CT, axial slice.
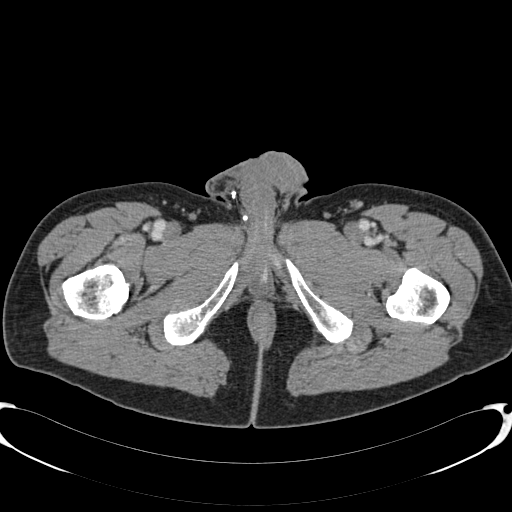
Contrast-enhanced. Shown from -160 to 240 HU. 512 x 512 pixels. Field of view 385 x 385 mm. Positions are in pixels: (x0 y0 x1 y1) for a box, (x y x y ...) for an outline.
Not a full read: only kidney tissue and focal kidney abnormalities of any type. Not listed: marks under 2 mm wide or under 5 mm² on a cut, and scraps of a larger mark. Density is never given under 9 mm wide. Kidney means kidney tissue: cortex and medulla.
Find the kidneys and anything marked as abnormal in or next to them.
This slice is roughly 21 cm below the level of the kidneys and shows no kidney.